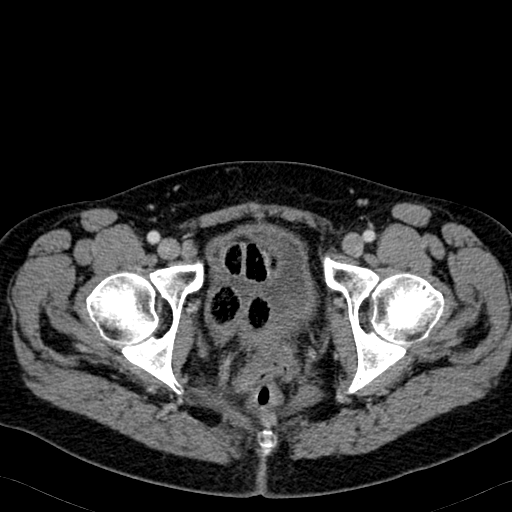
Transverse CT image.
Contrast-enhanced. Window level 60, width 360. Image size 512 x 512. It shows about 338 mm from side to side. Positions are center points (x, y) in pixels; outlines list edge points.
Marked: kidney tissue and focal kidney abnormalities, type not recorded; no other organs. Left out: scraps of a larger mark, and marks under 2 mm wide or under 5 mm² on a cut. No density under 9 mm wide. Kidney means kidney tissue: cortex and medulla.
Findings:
No kidney is on this slice, which lies about 16 cm below the level of the kidneys.